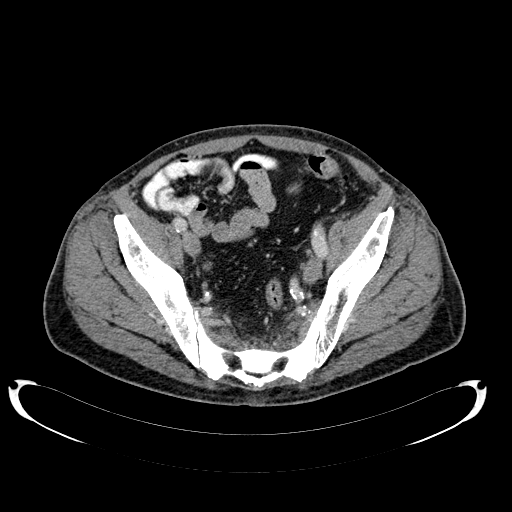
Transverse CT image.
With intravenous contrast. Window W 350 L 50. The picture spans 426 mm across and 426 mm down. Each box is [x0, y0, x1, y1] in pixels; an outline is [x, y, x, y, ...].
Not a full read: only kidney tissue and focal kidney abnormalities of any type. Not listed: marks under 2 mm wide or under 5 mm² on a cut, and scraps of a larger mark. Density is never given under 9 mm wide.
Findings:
This slice is roughly 10 cm below the level of the kidneys and shows no kidney.